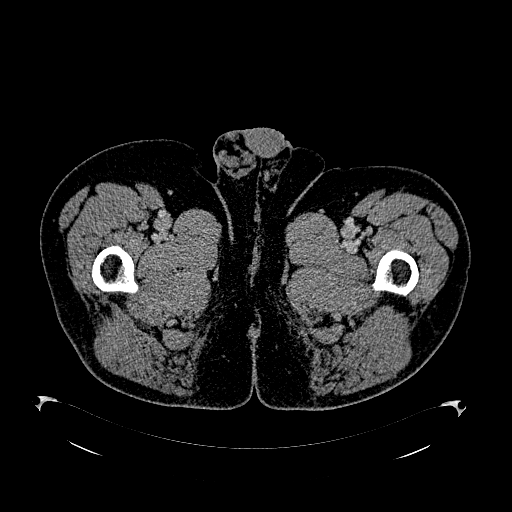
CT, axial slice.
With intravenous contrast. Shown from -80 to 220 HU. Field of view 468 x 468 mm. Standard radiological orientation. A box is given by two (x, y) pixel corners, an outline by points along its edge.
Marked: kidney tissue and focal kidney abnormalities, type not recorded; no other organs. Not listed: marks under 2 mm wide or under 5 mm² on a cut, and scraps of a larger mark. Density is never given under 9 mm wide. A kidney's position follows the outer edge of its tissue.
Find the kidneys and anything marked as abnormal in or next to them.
No kidney is on this slice, which lies roughly 30 cm below the level of the kidneys.